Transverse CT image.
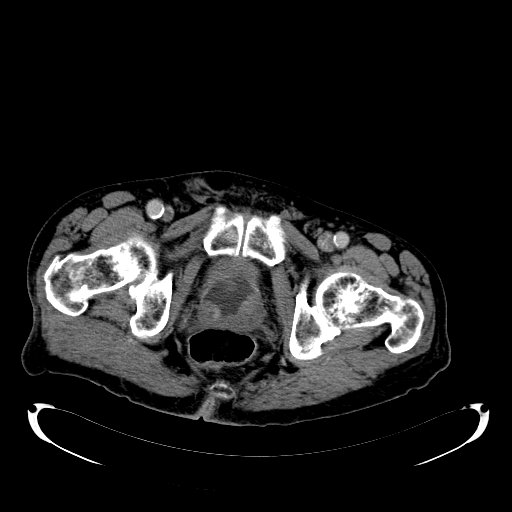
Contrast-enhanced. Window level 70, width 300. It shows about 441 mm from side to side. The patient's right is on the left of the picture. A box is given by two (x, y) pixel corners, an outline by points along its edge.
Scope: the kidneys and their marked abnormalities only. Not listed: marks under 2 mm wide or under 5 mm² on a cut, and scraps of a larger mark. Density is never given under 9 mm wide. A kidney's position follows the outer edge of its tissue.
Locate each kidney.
The slice lies below the level of the kidneys, by about 15 cm; no kidney tissue is cut.
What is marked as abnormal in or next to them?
None.